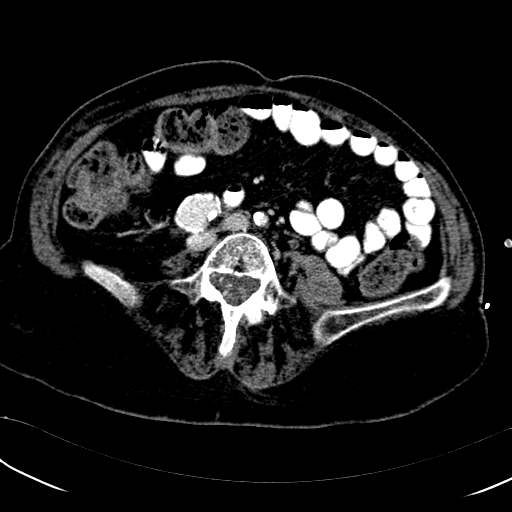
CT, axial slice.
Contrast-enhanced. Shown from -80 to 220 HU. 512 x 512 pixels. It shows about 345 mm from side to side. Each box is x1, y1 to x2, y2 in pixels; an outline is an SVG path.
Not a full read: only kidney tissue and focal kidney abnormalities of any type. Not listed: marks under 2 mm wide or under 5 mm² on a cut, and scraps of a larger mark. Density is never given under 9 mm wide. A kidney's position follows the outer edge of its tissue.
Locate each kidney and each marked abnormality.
No kidney is on this slice, which lies about 4 cm below the level of the kidney.